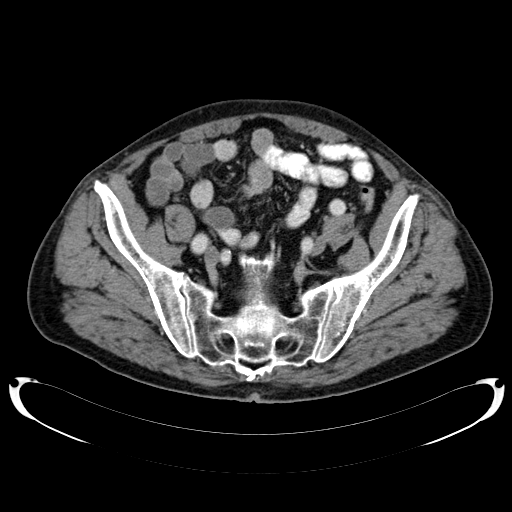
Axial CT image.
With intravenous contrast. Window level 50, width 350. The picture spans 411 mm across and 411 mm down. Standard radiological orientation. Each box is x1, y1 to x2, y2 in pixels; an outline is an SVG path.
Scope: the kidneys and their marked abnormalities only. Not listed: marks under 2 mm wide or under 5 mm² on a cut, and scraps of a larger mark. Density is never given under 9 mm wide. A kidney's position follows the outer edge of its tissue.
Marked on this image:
No kidney is on this slice, which lies roughly 8 cm below the level of the kidneys.